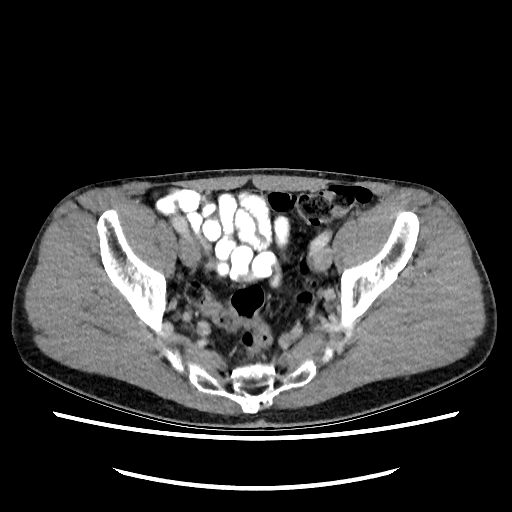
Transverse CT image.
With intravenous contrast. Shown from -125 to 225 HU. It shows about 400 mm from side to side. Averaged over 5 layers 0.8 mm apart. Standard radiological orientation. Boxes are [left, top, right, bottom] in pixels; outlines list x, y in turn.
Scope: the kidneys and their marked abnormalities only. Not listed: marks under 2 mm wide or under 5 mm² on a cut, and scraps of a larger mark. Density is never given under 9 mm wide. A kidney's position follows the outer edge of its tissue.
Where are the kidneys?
No kidney is on this slice, which lies about 14 cm below the level of the kidneys.
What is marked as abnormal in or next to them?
None.